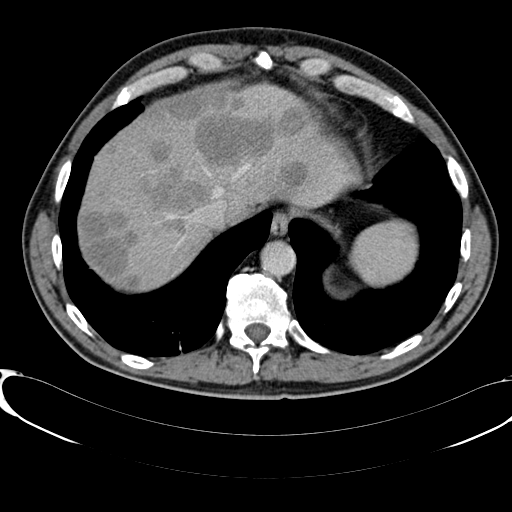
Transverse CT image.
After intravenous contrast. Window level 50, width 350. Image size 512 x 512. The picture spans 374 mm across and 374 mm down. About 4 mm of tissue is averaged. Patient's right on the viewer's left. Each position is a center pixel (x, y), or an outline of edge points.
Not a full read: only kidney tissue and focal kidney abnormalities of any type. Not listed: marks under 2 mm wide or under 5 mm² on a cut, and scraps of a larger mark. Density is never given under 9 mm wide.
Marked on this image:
This slice is about 4 cm above the level of the kidneys and shows no kidney.